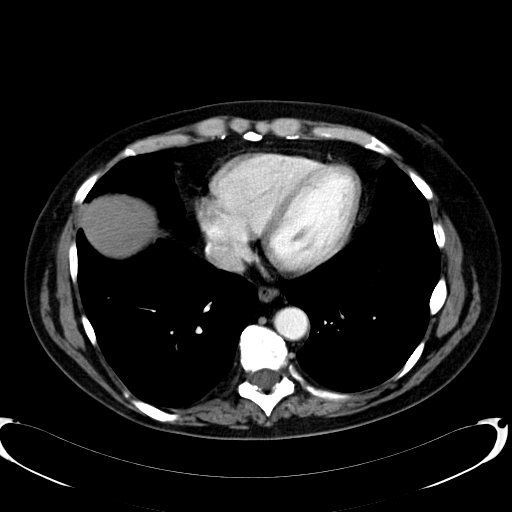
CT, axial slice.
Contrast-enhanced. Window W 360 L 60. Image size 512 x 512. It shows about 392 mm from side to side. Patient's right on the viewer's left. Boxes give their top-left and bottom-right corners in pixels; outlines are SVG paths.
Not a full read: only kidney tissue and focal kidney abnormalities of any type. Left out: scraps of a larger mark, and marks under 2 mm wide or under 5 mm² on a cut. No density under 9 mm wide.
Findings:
This slice is roughly 9 cm above the level of the kidneys and shows no kidney.